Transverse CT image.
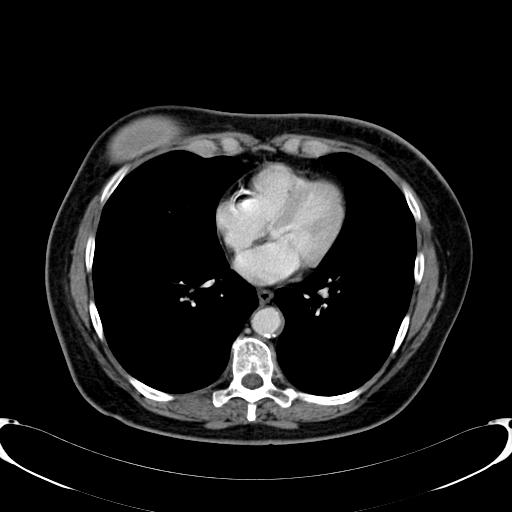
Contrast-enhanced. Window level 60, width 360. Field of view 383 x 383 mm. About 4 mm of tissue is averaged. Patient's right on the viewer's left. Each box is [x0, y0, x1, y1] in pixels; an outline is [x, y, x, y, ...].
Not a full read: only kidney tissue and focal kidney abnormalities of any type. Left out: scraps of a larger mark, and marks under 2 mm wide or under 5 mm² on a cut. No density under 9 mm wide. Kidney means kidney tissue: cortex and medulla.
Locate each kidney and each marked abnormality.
The slice lies above the level of the kidneys, by roughly 10 cm; no kidney tissue is cut.